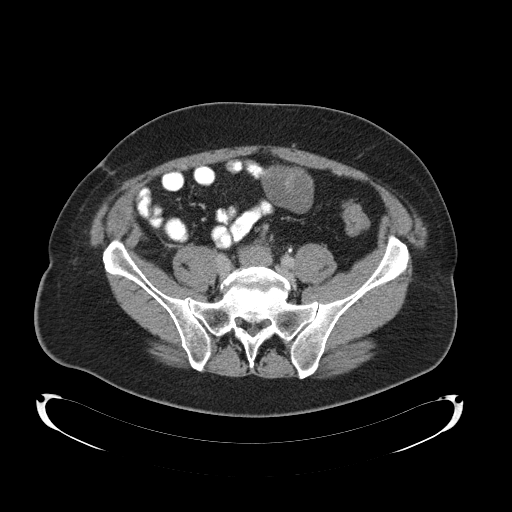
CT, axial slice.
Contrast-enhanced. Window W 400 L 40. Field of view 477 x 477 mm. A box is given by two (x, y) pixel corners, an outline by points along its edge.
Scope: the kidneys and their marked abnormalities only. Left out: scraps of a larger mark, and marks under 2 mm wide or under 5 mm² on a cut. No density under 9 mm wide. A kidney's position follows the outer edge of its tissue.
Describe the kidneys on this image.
No kidney is on this slice, which lies roughly 9 cm below the level of the kidneys.